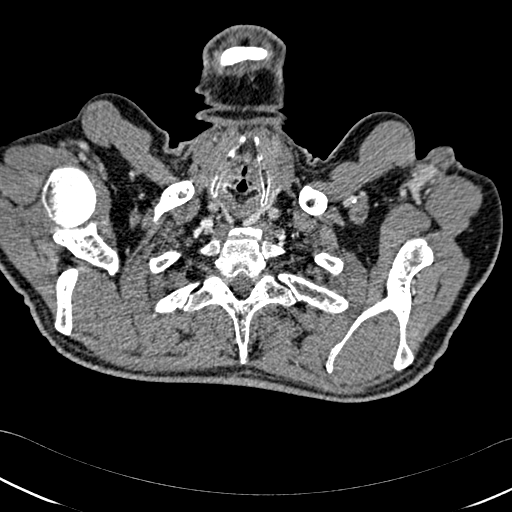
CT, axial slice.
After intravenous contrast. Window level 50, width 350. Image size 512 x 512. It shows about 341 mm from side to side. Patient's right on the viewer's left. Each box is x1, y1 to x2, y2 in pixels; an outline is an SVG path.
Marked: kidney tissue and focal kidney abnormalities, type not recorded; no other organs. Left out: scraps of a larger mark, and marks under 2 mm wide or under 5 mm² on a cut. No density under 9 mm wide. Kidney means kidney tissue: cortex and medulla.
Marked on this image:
This slice is roughly 25 cm above the level of the kidneys and shows no kidney.